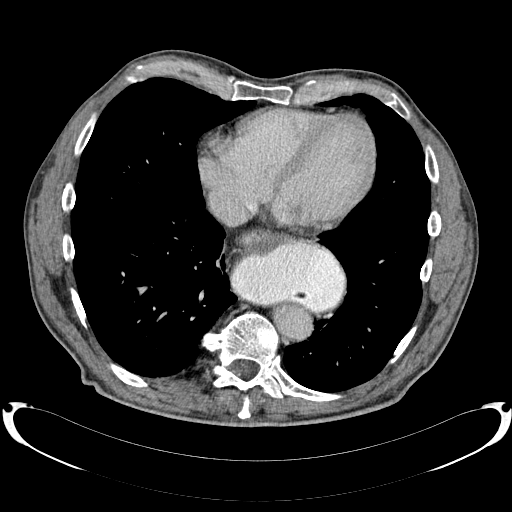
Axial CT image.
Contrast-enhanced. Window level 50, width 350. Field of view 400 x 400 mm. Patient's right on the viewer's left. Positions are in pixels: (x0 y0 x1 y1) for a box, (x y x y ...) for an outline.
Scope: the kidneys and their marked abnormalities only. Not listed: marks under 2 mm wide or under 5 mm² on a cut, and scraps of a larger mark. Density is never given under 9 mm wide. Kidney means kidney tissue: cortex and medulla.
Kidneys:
This slice is about 3 cm above the level of the kidneys and shows no kidney.